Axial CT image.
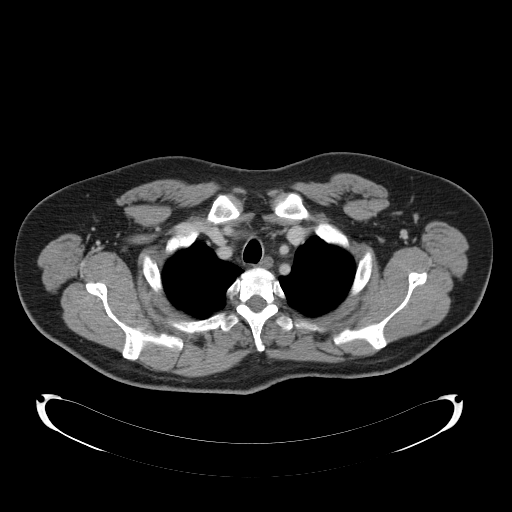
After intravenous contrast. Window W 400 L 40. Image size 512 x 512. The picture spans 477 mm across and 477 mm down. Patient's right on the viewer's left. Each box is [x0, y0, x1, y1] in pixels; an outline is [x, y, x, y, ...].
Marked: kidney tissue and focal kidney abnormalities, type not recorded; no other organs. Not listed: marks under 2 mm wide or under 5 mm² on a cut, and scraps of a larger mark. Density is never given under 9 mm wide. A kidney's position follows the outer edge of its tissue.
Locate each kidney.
No kidney is on this slice, which lies roughly 23 cm above the level of the kidneys.
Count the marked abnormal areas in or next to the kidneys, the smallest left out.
None.